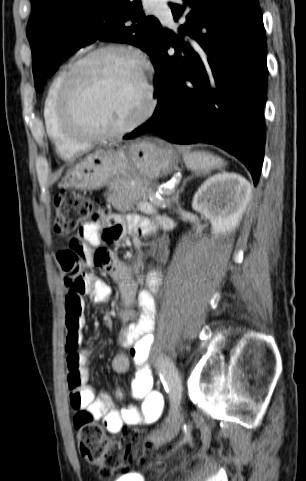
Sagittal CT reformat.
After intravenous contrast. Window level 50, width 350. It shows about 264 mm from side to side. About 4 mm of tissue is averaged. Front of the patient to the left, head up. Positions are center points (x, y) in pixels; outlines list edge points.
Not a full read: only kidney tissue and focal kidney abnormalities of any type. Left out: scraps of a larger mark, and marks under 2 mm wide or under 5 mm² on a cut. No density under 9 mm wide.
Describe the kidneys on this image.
Left kidney tissue: outline (224, 172) (238, 173) (244, 176) (252, 185) (253, 190) (247, 212) (239, 228) (237, 228) (228, 235) (216, 235) (216, 233) (212, 230) (211, 223) (209, 220) (193, 209) (192, 201) (198, 188) (202, 185) (205, 180) (215, 174).
The left kidney shows no marked focal abnormality here.